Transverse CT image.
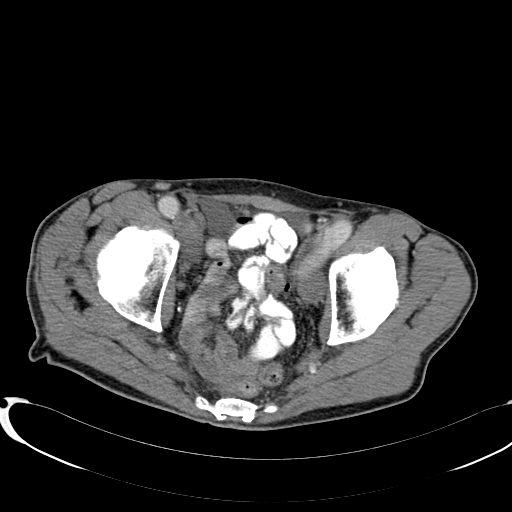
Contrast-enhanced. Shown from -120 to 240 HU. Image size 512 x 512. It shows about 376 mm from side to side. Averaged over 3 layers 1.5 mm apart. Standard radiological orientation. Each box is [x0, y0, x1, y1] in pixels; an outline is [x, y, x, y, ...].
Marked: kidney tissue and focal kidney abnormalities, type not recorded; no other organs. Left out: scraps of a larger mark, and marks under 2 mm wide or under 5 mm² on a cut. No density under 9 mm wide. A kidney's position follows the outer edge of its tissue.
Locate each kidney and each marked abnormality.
This slice is about 16 cm below the level of the kidneys and shows no kidney.